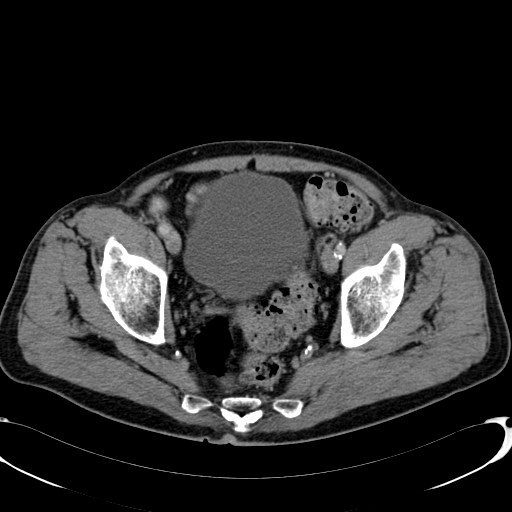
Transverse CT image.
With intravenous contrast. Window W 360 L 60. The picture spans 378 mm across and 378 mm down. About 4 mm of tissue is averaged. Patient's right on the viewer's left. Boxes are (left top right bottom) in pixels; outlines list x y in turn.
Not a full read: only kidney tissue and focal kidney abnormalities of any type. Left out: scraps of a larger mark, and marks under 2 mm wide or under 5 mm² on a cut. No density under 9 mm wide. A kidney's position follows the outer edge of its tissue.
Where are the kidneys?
The slice lies below the level of the kidneys, by roughly 10 cm; no kidney tissue is cut.
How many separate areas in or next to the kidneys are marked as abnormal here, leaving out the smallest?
None.